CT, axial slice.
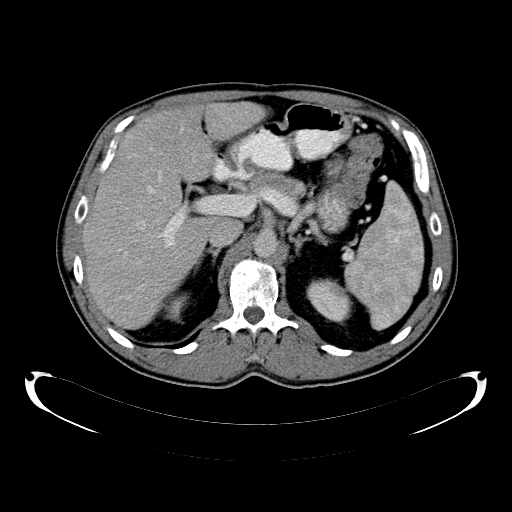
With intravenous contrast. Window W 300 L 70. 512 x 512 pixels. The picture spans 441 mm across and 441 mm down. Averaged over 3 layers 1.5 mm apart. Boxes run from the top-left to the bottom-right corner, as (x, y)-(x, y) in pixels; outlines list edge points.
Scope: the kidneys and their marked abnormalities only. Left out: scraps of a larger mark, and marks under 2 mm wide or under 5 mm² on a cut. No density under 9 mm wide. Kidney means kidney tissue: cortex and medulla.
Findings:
Right kidney tissue: (165, 292)-(187, 320); the slice crosses its upper pole. Left kidney (305, 277)-(354, 325), at the level of its upper pole.
[{"finding": "abnormality", "kidney": "left", "notes": "seen only at its margin on this cut", "location": "(332, 283)-(343, 292)"}]
No focal abnormality is marked in the right kidney on this image.